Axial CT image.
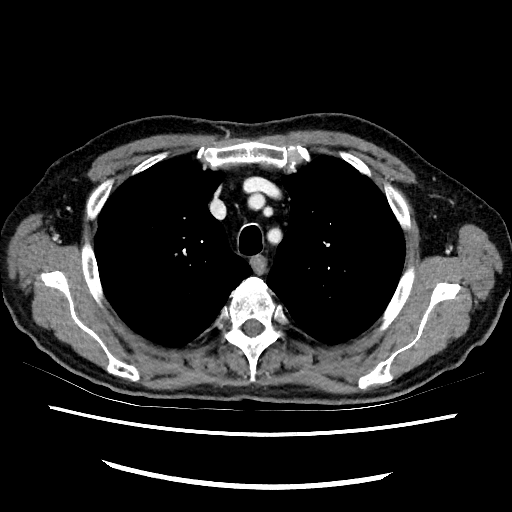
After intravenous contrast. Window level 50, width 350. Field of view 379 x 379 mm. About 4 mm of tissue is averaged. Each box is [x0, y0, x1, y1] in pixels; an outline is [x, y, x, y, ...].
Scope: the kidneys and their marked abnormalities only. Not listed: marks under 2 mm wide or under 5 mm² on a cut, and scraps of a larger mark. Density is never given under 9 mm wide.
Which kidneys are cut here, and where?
No kidney is on this slice, which lies roughly 22 cm above the level of the kidneys.
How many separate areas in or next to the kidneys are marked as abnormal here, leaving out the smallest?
None.